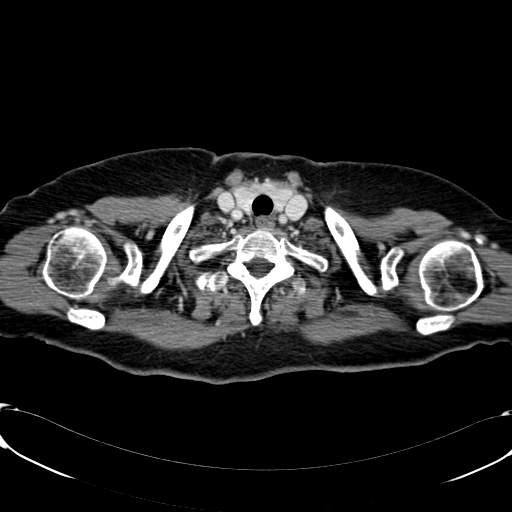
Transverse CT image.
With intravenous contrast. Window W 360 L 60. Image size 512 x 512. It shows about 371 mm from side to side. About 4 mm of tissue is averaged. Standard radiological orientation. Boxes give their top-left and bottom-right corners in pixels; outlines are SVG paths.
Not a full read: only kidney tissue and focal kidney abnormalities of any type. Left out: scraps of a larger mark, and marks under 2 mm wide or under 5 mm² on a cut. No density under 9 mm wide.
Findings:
No kidney is on this slice, which lies roughly 24 cm above the level of the kidneys.